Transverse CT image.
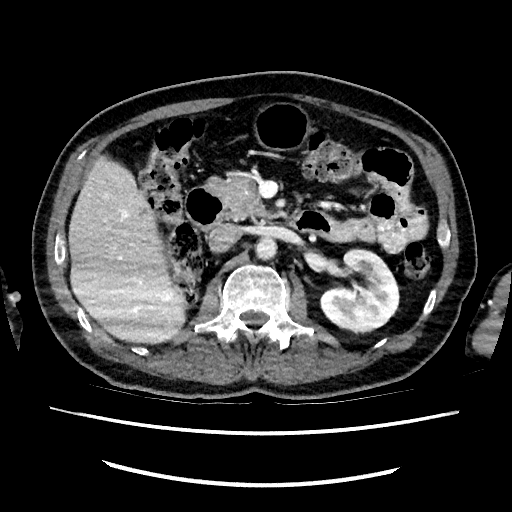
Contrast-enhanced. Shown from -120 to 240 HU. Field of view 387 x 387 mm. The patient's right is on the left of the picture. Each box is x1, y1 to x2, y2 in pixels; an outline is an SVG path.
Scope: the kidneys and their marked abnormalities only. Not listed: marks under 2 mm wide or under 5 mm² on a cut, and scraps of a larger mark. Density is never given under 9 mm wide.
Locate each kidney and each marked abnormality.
The right renal fossa holds no kidney. Left kidney tissue: outline M354 249L371 251L381 258L391 271L396 283L398 284L399 305H397L396 311L383 325L372 331H353L337 325L325 315L320 303L323 293L333 288H340L355 292L359 289L364 288L367 285V282L358 273L348 268L343 261L344 254L347 251Z; the slice crosses its mid portion.
No focal abnormality is marked in the left kidney on this image.